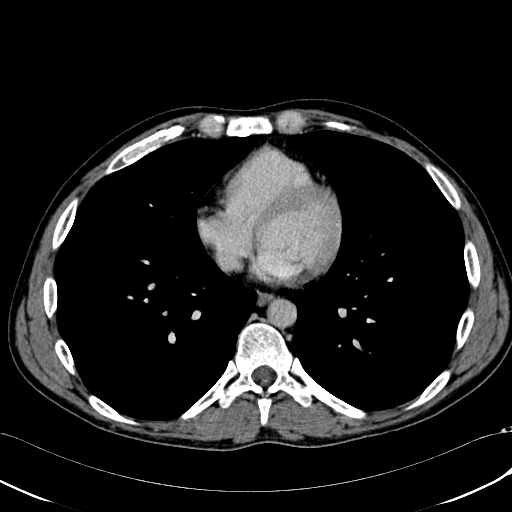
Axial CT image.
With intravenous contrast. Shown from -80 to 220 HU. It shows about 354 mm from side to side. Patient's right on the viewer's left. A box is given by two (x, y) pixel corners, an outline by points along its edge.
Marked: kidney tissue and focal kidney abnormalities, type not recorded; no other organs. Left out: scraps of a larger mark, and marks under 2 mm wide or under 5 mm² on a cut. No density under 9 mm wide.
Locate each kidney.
The slice lies above the level of the kidneys, by about 11 cm; no kidney tissue is cut.
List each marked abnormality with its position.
None.